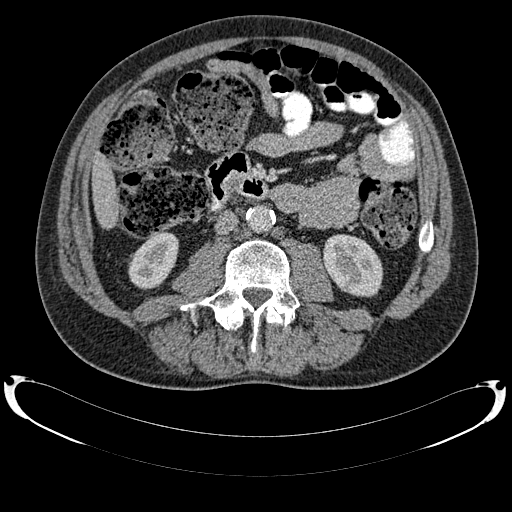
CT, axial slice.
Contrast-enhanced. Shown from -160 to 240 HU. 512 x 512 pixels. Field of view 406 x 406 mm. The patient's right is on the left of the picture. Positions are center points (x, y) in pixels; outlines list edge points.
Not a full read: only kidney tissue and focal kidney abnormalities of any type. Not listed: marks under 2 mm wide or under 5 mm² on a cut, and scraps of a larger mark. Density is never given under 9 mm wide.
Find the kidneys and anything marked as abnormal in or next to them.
Right kidney tissue: outline (160, 233) (171, 233) (170, 234) (177, 239) (178, 255) (176, 262) (162, 284) (153, 288) (141, 288) (135, 285) (130, 277) (129, 267) (131, 260) (138, 248) (147, 239), cut through its lower pole. Left kidney tissue: outline (337, 234) (346, 234) (358, 237) (368, 243) (375, 251) (382, 265) (381, 283) (376, 295) (368, 297) (353, 295) (340, 288) (327, 272) (323, 258) (323, 247) (326, 240) (330, 236), at the level of its lower pole.